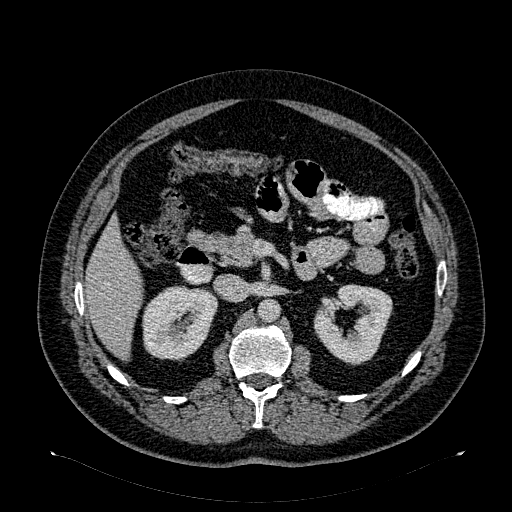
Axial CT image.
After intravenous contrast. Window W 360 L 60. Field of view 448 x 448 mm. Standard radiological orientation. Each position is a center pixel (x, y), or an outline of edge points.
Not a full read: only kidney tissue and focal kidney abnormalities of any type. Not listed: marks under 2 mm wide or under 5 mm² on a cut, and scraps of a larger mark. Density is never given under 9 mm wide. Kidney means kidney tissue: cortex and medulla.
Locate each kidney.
Right kidney tissue: outline (173, 287) (185, 287) (193, 291) (197, 289) (208, 289) (212, 291) (213, 296) (217, 301) (217, 310) (214, 315) (213, 321) (211, 322) (207, 336) (197, 350) (182, 359) (155, 357) (146, 349) (144, 341) (145, 313) (147, 306) (153, 299) (156, 298) (163, 291). Left kidney tissue: outline (349, 285) (377, 289) (387, 295) (391, 301) (391, 310) (388, 316) (381, 341) (375, 352) (368, 359) (362, 362) (346, 362) (338, 358) (329, 351) (321, 341) (315, 328) (316, 317) (320, 313) (326, 312) (335, 321) (338, 331) (346, 339) (348, 340) (351, 338) (356, 330) (356, 319) (360, 311) (346, 306) (340, 301) (338, 297) (340, 289), at the level of its mid portion.
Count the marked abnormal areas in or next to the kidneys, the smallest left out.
None.
No abnormality is recorded in either kidney on this cut.